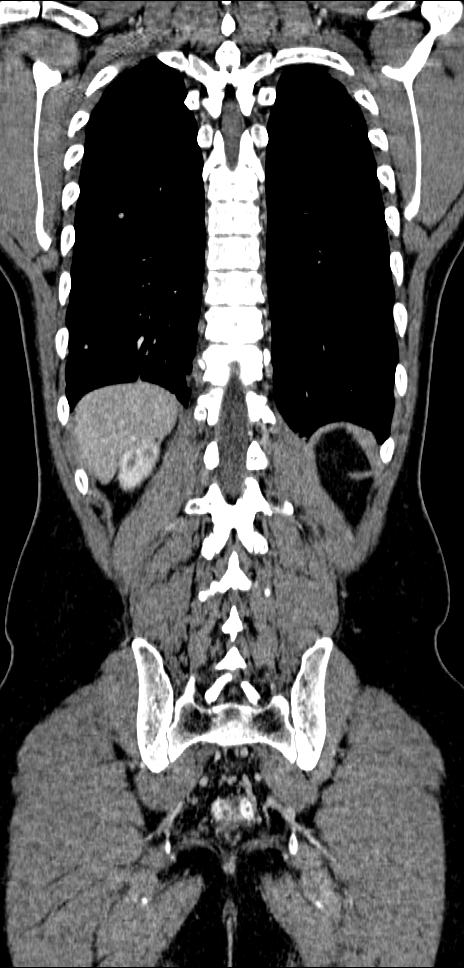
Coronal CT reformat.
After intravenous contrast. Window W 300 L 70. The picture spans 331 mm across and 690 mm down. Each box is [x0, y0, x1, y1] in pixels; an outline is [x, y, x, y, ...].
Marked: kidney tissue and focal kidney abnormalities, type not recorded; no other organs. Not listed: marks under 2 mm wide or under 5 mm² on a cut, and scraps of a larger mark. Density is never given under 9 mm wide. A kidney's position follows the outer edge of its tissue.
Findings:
The right renal parenchyma is at [117, 438, 162, 492]. No left kidney on this image.
The right kidney shows no marked lesion here.